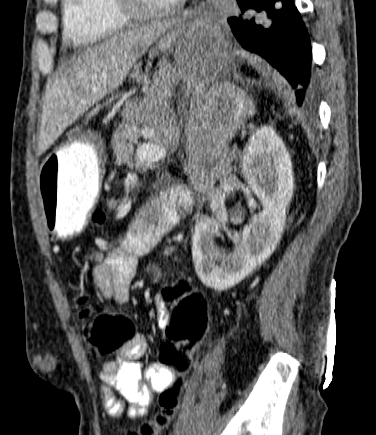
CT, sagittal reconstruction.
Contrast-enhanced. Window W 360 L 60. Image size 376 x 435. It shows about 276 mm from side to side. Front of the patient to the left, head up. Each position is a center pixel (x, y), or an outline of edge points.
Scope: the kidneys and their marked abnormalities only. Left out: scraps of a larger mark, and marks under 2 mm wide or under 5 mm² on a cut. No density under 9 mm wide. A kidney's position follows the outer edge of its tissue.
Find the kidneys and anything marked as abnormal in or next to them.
Left kidney tissue: outline (263, 127) (272, 127) (276, 131) (275, 133) (280, 137) (282, 143) (285, 146) (284, 150) (287, 153) (292, 164) (290, 172) (293, 176) (293, 188) (287, 205) (285, 219) (280, 232) (280, 237) (276, 245) (276, 248) (270, 254) (269, 257) (256, 266) (237, 284) (235, 284) (227, 290) (214, 290) (203, 283) (201, 277) (198, 274) (198, 271) (194, 267) (192, 245) (195, 234) (195, 227) (197, 225) (197, 221) (203, 216) (207, 216) (217, 221) (221, 221) (225, 225) (230, 228) (222, 229) (219, 232) (220, 235) (214, 238) (214, 240) (217, 246) (224, 253) (231, 253) (234, 250) (235, 247) (233, 245) (233, 240) (229, 236) (229, 230) (234, 233) (239, 233) (244, 229) (244, 227) (249, 227) (252, 223) (252, 217) (263, 209) (264, 207) (262, 203) (247, 182) (246, 175) (244, 173) (244, 150) (249, 144) (252, 137) (255, 135) (254, 134) (258, 133).
The left kidney shows no marked focal lesion here.